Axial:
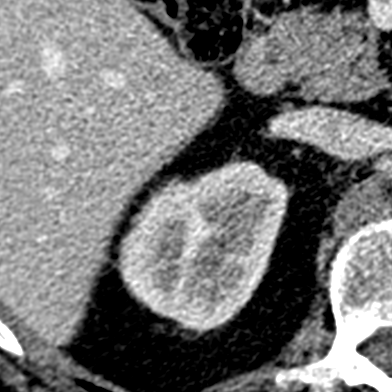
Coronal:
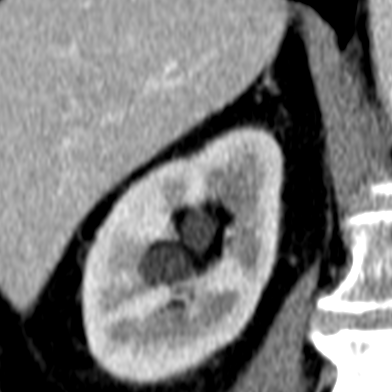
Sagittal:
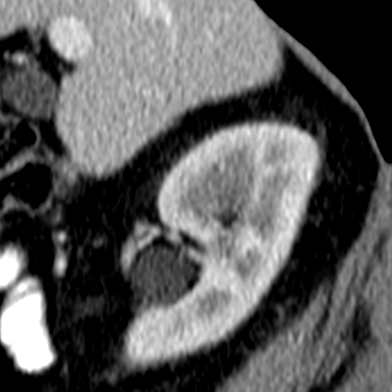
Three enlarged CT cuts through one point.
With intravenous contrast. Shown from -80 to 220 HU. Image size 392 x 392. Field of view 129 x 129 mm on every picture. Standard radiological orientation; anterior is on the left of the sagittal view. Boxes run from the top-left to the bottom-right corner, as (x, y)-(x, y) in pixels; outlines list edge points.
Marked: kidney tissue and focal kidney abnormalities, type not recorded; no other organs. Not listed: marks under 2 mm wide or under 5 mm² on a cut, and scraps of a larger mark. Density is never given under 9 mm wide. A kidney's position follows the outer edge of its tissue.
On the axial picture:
The right renal parenchyma is at (118, 160)-(292, 335), at the level of its upper pole.
No lesion is recorded in the right kidney on this cut.
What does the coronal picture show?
The right renal parenchyma is at (79, 123)-(287, 387).
No lesion is recorded in the right kidney on this cut.
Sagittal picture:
Right kidney (122, 118)-(322, 371).
No lesion is recorded in the right kidney on this cut.